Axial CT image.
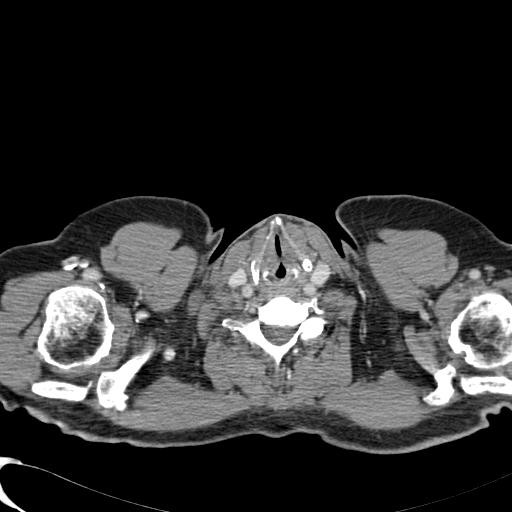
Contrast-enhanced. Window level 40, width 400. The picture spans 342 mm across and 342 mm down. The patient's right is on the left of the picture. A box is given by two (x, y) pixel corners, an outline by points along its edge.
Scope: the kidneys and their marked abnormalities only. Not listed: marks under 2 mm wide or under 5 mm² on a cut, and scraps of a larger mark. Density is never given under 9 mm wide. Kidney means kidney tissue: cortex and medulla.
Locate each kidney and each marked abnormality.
This slice is roughly 30 cm above the level of the kidneys and shows no kidney.